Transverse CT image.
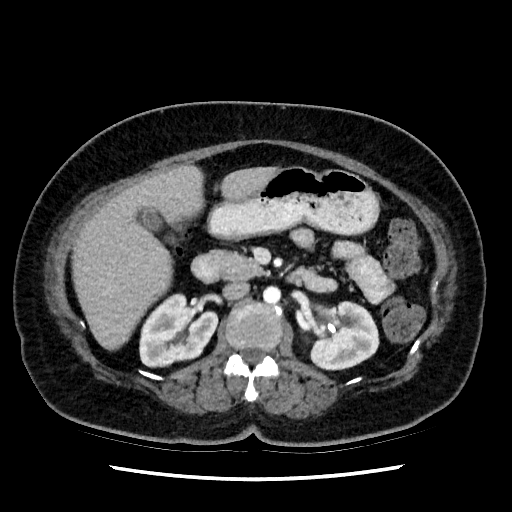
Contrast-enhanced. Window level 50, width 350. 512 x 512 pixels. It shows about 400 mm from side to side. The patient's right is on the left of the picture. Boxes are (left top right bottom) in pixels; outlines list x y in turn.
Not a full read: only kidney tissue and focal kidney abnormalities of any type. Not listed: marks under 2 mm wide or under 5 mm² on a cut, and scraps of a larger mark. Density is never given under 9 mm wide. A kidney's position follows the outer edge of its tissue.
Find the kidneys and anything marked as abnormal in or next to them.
The right renal parenchyma is at (138 292 220 369), at the level of its middle third. Left kidney (309 299 381 372), cut through its middle third.
No focal abnormality is marked in either kidney on this image.